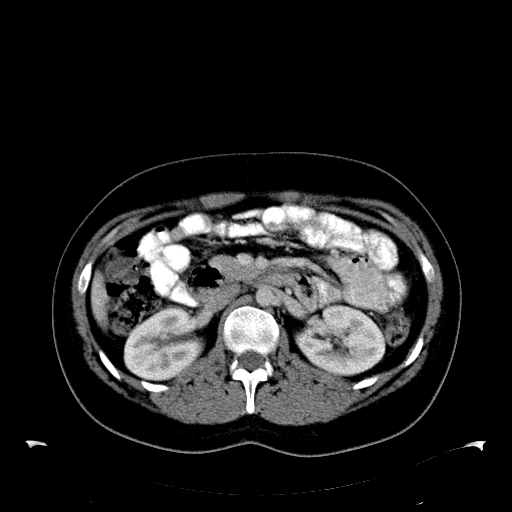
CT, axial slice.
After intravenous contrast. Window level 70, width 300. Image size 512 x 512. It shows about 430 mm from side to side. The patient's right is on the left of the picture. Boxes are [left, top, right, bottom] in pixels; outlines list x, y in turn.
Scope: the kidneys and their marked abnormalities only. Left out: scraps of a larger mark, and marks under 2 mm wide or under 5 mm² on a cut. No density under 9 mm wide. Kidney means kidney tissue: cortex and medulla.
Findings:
Right kidney tissue: [122, 306, 206, 382], cut through its mid portion. Left kidney tissue: [293, 304, 388, 378], at the level of its mid portion.
No focal abnormality is recorded in either kidney on this cut.